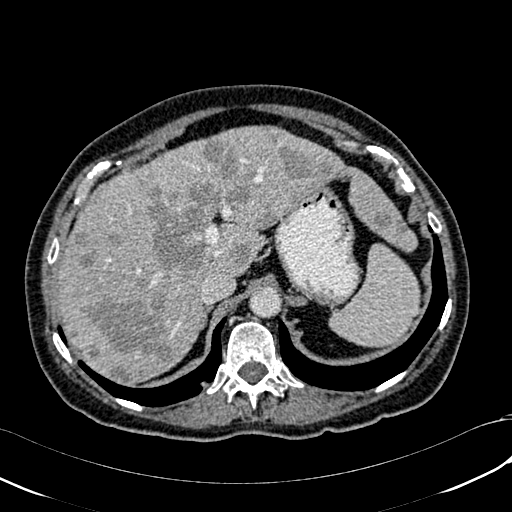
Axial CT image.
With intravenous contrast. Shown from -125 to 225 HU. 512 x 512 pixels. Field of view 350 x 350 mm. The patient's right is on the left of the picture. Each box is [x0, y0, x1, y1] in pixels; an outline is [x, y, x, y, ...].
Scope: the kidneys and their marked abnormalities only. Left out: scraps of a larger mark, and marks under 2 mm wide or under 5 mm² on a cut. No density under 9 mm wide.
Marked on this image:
The slice lies above the level of the kidneys, by less than 3 cm; no kidney tissue is cut.